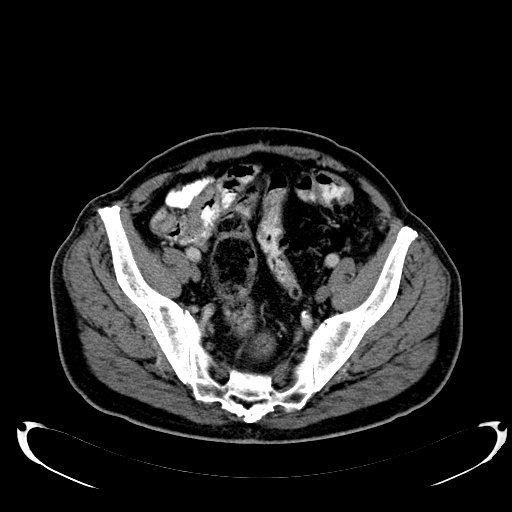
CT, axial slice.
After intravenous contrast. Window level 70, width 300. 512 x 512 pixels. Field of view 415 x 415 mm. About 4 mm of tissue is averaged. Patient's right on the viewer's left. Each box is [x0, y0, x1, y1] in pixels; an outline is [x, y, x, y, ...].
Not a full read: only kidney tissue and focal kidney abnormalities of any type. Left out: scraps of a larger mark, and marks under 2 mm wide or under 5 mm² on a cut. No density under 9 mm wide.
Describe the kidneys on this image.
This slice is about 9 cm below the level of the kidneys and shows no kidney.